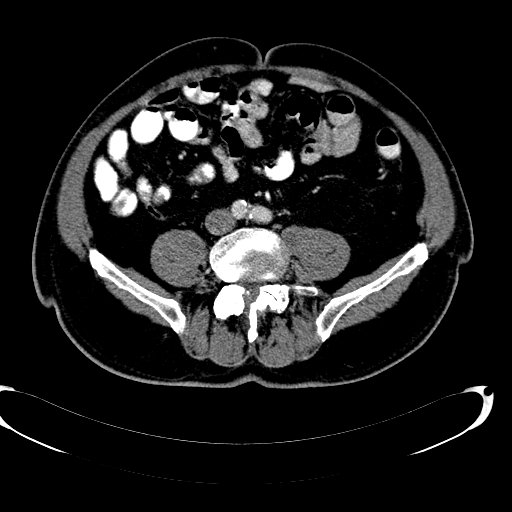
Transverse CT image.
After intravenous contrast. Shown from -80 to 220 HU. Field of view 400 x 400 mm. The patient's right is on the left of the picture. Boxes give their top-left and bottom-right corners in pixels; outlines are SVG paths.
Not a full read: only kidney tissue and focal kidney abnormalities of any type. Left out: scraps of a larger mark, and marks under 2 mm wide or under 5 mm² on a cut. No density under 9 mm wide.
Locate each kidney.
The slice lies below the level of the kidney, by about 3 cm; no kidney tissue is cut.
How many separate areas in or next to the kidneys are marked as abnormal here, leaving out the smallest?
None.